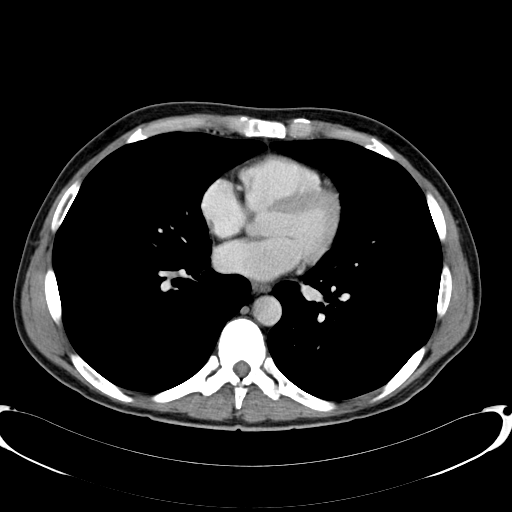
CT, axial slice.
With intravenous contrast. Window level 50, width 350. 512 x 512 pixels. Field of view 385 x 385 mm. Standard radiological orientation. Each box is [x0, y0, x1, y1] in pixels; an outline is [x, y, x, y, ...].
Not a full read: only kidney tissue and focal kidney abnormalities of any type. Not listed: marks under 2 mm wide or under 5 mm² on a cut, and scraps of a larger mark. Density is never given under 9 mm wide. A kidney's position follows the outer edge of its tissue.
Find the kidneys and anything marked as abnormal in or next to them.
The slice lies above the level of the kidneys, by roughly 12 cm; no kidney tissue is cut.